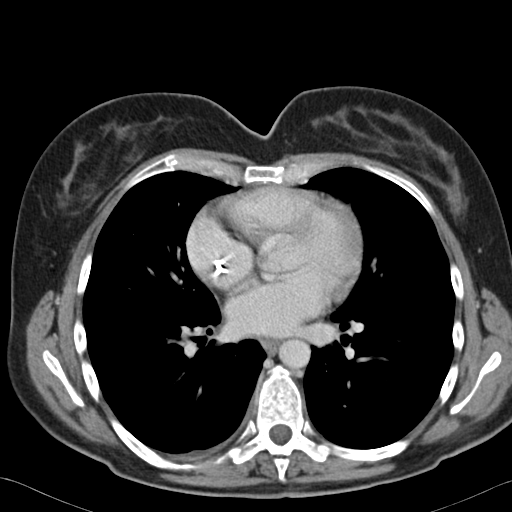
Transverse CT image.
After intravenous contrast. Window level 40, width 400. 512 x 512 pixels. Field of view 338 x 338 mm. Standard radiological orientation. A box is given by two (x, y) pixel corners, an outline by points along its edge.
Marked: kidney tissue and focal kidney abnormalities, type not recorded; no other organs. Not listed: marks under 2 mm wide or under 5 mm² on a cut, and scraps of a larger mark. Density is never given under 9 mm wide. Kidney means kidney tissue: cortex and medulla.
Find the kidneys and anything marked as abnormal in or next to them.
The slice lies above the level of the kidneys, by about 9 cm; no kidney tissue is cut.